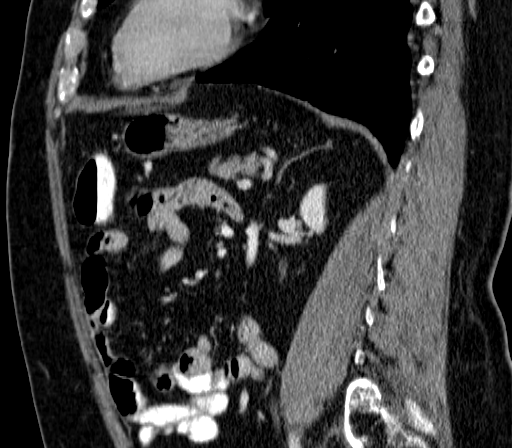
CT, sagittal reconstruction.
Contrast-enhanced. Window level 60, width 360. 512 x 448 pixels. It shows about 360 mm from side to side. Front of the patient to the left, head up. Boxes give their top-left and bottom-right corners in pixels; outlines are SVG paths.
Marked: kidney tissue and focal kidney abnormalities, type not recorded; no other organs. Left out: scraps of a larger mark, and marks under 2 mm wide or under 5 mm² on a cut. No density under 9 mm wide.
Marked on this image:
The left renal parenchyma is at x1=298 y1=182 x2=329 y2=236.
No lesion is recorded in the left kidney on this cut.